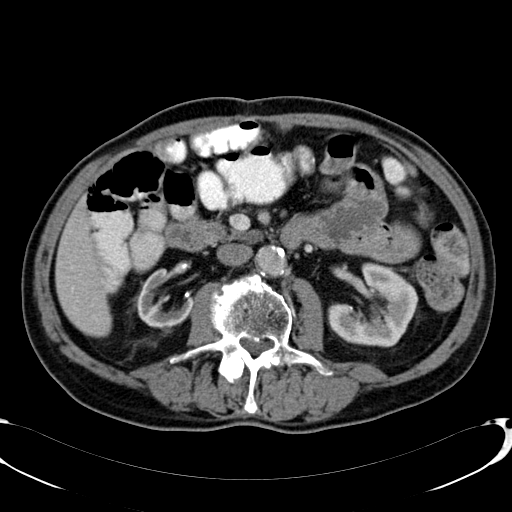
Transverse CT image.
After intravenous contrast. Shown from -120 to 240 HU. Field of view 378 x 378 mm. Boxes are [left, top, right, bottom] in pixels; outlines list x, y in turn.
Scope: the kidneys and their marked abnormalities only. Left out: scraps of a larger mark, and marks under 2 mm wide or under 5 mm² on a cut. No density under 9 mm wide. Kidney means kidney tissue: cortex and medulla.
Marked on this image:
Right kidney tissue: outline [160, 269, 166, 269, 167, 274, 165, 279, 157, 287, 153, 294, 153, 300, 156, 304, 159, 305, 165, 311, 169, 312, 180, 308, 186, 299, 192, 298, 193, 300, 193, 306, 189, 315, 180, 323, 169, 327, 149, 326, 141, 319, 138, 311, 138, 301, 145, 282, 152, 274], cut through its middle third. Left kidney tissue: outline [368, 263, 378, 264, 382, 265, 383, 267, 390, 268, 391, 270, 402, 276, 413, 287, 418, 297, 416, 312, 414, 313, 414, 316, 410, 321, 408, 328, 406, 329, 401, 339, 397, 342, 397, 344, 392, 345, 391, 347, 382, 347, 381, 345, 351, 343, 350, 341, 344, 340, 342, 337, 337, 335, 329, 324, 330, 306, 336, 305, 337, 303, 340, 303, 341, 305, 351, 306, 354, 309, 356, 315, 361, 320, 368, 321, 369, 321, 372, 317, 380, 313, 381, 309, 386, 308, 386, 300, 379, 297, 378, 292, 376, 290, 372, 290, 368, 286, 366, 280, 364, 279, 362, 268, 364, 264], cut through its middle third.
No focal abnormality is marked in either kidney on this image.